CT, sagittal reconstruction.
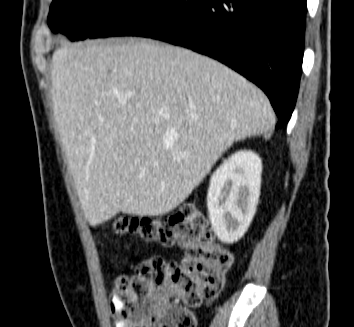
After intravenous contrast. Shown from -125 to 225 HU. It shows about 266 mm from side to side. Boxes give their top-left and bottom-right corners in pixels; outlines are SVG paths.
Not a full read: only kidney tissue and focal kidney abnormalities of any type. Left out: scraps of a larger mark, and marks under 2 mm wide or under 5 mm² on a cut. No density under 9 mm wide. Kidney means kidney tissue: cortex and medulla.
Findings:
Right kidney x1=204 y1=150 x2=264 y2=245.
No lesion is recorded in the right kidney on this cut.